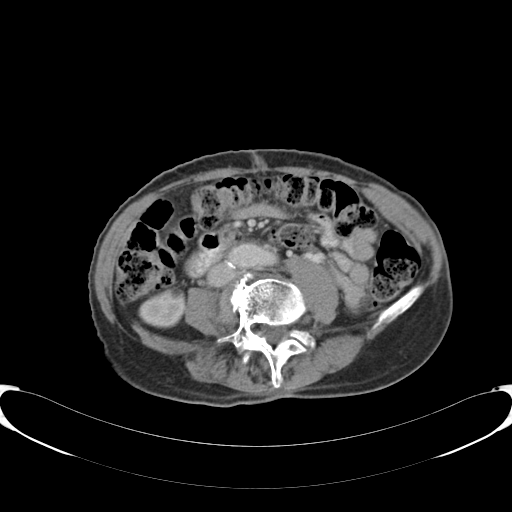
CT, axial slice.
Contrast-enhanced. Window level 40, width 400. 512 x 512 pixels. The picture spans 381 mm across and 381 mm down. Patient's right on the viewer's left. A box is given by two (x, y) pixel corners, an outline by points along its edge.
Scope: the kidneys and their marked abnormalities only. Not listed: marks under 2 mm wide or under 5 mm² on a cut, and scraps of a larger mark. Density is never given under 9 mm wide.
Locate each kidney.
Right kidney tissue: (137, 288)-(188, 329), cut through its lower pole. No left kidney on this image.
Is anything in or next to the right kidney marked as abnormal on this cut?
Yes. Lesion of the right kidney, anteromedial part, 8 x 7 mm, at (170, 287)-(182, 299).
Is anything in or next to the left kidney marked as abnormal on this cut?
No.